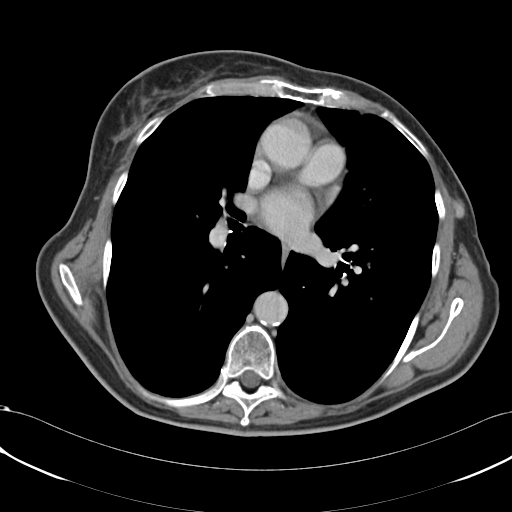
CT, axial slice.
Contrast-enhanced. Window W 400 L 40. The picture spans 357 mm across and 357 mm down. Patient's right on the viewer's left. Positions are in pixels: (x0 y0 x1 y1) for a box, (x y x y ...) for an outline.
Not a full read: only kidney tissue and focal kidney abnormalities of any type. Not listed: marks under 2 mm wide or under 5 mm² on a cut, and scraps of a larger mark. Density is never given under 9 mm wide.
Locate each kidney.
The slice lies above the level of the kidneys, by roughly 16 cm; no kidney tissue is cut.
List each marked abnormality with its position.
None.